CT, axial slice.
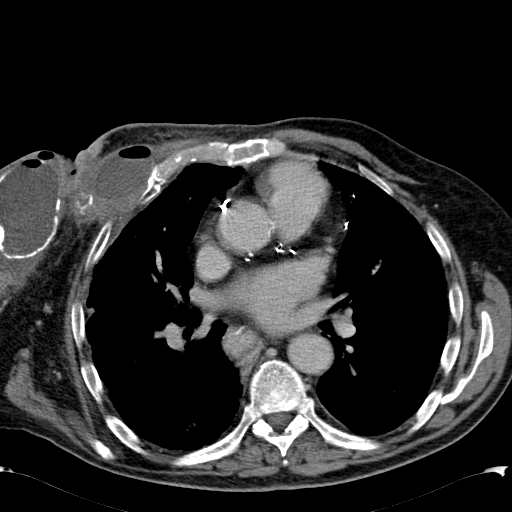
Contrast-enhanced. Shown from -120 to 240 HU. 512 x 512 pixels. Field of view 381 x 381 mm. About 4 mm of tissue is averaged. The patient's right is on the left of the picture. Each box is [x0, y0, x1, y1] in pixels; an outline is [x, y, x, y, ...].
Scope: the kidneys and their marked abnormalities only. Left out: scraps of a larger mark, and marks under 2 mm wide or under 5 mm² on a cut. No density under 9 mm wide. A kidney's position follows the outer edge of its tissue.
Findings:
This slice is about 13 cm above the level of the kidneys and shows no kidney.